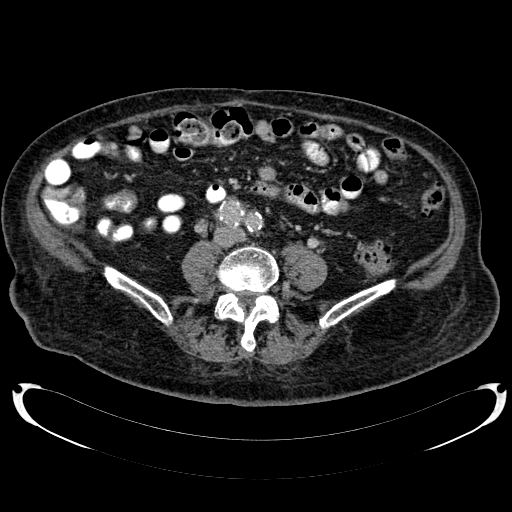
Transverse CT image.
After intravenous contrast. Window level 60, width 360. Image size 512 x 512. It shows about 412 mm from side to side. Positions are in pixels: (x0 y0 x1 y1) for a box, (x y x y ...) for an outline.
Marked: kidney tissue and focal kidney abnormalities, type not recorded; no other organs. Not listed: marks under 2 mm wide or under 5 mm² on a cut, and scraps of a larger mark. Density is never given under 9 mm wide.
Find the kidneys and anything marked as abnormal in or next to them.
This slice is less than 3 cm below the level of the kidneys and shows no kidney.